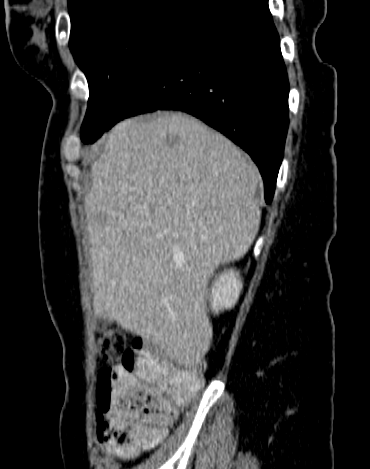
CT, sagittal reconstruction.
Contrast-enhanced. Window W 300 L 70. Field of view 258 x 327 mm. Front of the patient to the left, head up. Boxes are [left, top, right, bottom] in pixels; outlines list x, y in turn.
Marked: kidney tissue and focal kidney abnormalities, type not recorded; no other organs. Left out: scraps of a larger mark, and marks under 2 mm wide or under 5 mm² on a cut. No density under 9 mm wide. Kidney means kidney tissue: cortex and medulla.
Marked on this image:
Right kidney tissue: [210, 269, 244, 315].
The right kidney shows no marked lesion here.